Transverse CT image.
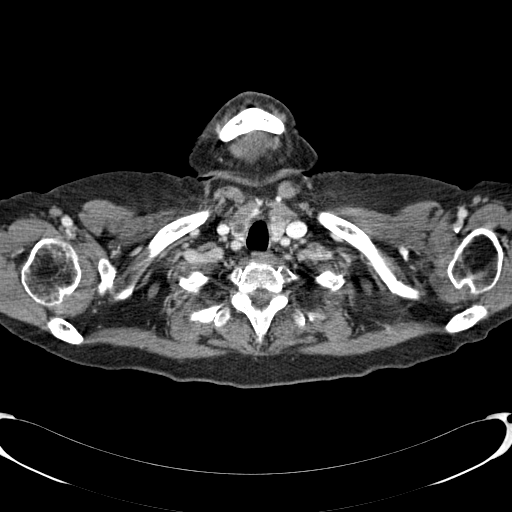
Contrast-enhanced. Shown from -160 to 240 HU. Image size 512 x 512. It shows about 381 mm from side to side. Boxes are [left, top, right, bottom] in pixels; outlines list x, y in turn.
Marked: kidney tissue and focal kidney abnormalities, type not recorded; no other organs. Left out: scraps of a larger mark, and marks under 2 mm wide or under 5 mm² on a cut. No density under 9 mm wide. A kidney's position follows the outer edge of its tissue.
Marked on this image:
The slice lies above the level of the kidney, by roughly 26 cm; no kidney tissue is cut.